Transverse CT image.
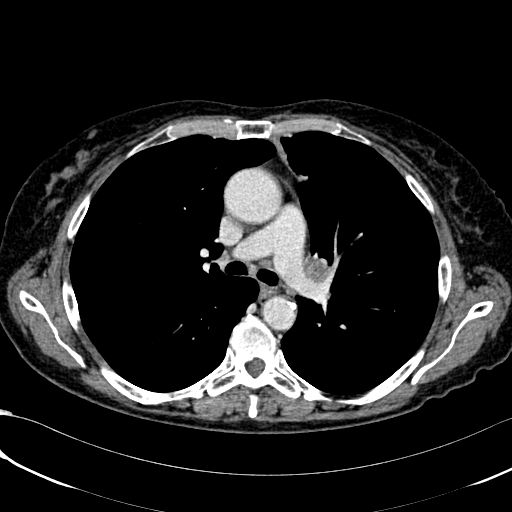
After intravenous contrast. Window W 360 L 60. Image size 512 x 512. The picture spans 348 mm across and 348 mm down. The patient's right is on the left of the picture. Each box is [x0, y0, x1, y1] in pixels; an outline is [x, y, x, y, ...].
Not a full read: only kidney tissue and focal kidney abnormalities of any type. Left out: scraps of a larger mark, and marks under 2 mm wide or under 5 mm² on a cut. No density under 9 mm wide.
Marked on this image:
No kidney is on this slice, which lies roughly 16 cm above the level of the kidneys.